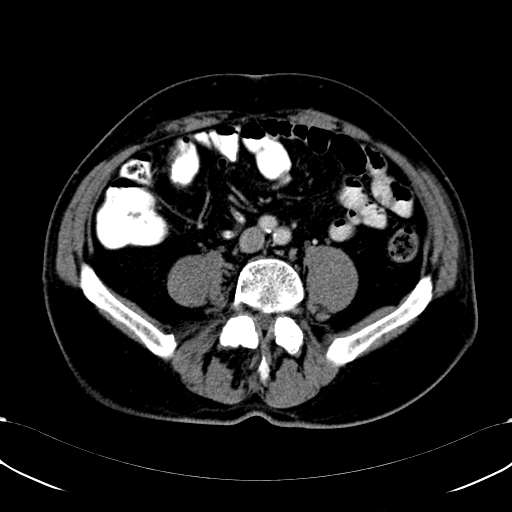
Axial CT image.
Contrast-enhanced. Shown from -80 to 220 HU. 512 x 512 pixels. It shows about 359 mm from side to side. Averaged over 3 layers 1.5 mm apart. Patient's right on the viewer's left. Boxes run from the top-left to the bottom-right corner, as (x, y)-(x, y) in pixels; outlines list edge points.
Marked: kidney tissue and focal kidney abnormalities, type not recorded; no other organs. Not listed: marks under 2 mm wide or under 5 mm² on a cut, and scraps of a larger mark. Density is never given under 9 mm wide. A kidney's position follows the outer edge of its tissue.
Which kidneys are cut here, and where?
The slice lies below the level of the kidneys, by less than 3 cm; no kidney tissue is cut.
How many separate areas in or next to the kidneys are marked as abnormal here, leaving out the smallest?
None.